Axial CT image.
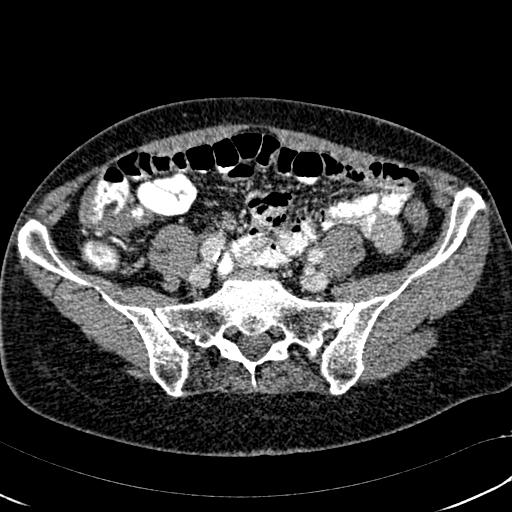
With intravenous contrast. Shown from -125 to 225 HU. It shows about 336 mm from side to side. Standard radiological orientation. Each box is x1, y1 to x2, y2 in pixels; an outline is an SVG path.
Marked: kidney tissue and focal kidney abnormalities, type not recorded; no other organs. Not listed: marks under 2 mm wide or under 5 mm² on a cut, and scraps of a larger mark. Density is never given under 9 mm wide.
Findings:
No kidney is on this slice, which lies about 6 cm below the level of the kidneys.